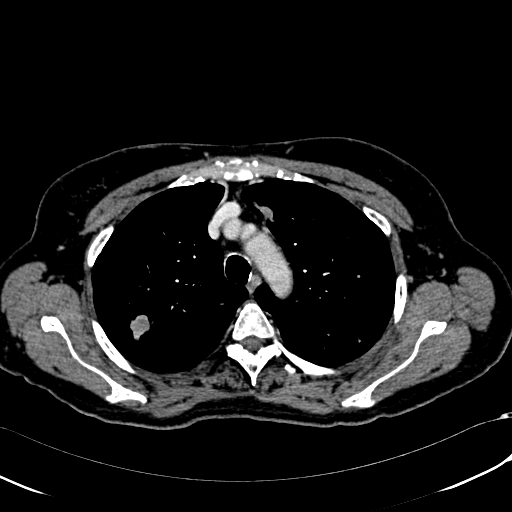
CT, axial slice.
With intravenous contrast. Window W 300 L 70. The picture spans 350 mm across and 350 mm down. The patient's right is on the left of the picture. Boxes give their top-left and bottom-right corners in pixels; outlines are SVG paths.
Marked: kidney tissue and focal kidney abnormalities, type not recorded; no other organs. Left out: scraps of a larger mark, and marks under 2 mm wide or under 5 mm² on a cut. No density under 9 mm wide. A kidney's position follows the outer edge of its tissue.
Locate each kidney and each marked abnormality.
No kidney is on this slice, which lies about 21 cm above the level of the kidneys.